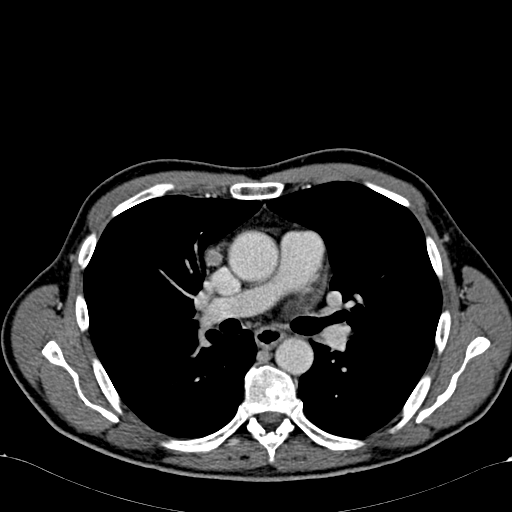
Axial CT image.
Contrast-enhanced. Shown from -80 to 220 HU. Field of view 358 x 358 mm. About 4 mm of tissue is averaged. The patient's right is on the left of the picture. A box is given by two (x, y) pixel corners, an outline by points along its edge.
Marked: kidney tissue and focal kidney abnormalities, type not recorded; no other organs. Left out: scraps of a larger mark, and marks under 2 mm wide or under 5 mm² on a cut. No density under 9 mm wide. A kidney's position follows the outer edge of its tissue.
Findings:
No kidney is on this slice, which lies roughly 15 cm above the level of the kidney.